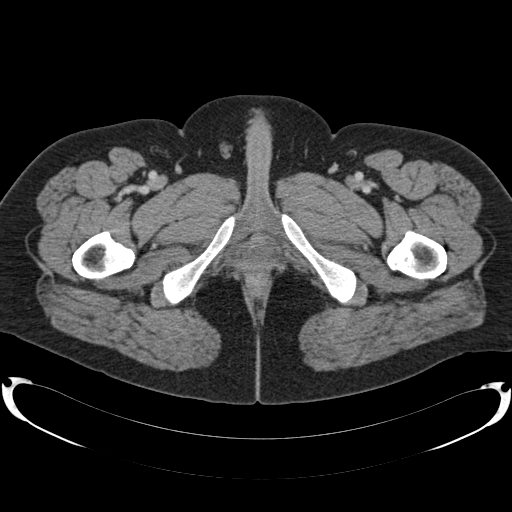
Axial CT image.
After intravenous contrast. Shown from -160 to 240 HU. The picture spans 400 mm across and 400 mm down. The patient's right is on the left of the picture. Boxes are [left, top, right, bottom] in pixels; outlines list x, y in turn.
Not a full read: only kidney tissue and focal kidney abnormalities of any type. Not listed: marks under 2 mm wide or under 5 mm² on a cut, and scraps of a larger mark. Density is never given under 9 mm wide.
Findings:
This slice is roughly 25 cm below the level of the kidneys and shows no kidney.